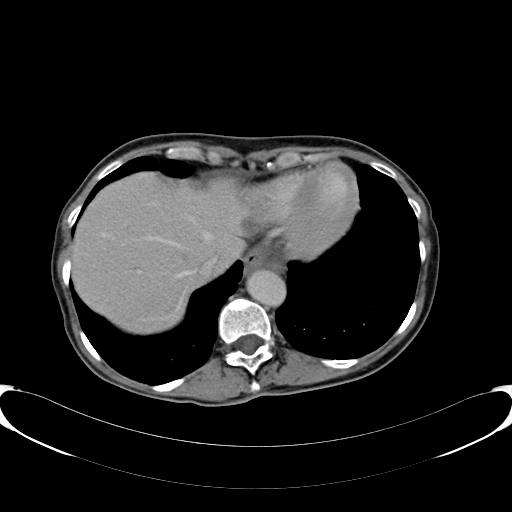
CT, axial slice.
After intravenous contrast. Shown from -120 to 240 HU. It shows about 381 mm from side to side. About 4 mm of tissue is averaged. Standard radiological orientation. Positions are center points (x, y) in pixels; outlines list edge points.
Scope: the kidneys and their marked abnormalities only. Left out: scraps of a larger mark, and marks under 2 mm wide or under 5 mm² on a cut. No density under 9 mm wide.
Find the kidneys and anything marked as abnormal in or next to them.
This slice is about 3 cm above the level of the kidneys and shows no kidney.